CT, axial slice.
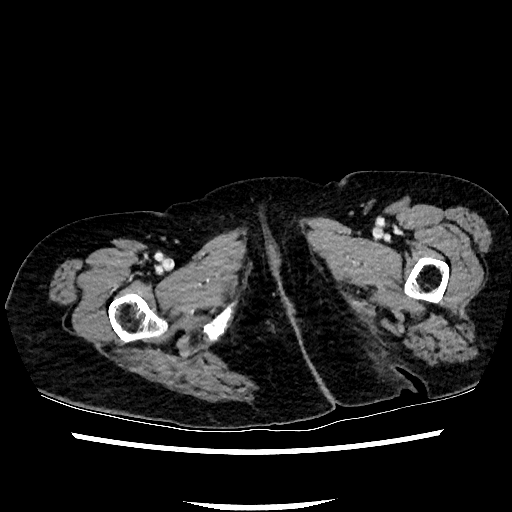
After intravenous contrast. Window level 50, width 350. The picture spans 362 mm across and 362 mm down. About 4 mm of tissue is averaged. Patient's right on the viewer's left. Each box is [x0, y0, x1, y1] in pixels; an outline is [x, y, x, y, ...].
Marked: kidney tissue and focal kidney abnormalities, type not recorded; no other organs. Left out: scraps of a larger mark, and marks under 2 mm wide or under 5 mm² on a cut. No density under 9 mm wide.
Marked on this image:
The slice lies below the level of the kidneys, by about 22 cm; no kidney tissue is cut.